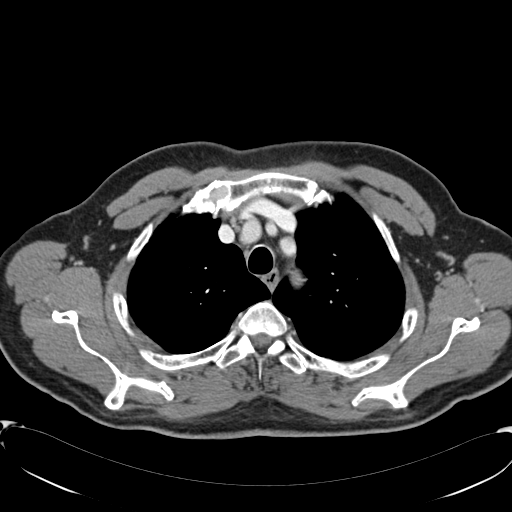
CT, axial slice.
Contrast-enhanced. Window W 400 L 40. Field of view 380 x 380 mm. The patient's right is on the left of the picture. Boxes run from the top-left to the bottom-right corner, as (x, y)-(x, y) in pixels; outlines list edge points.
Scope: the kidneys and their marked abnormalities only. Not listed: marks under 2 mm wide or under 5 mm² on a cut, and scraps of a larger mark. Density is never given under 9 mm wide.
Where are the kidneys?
This slice is about 22 cm above the level of the kidney and shows no kidney.
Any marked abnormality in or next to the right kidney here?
No.
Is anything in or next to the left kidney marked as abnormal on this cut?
No.